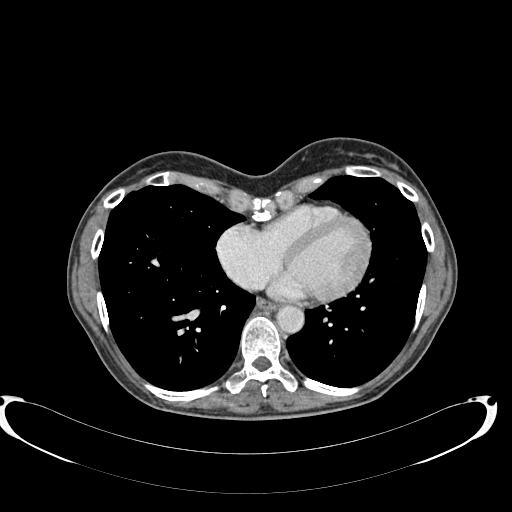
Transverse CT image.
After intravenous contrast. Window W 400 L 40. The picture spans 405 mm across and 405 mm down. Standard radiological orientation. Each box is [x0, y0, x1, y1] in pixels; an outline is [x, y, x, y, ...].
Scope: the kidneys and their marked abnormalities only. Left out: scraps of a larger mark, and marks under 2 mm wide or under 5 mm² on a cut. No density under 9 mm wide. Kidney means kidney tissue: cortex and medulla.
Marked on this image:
This slice is roughly 8 cm above the level of the kidney and shows no kidney.